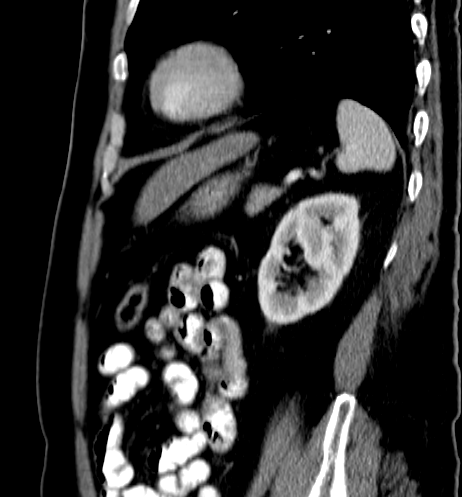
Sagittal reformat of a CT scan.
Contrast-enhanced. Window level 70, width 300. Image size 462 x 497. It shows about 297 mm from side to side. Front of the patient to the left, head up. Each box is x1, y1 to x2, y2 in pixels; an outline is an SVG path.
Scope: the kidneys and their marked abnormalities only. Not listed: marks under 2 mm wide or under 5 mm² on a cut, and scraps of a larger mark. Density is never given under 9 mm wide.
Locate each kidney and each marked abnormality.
The left renal parenchyma is at x1=256 y1=192 x2=361 y2=326.
[{"finding": "lesion", "kidney": "left", "notes": "only its edge is cut here", "location": "x1=291 y1=204 x2=298 y2=211"}]